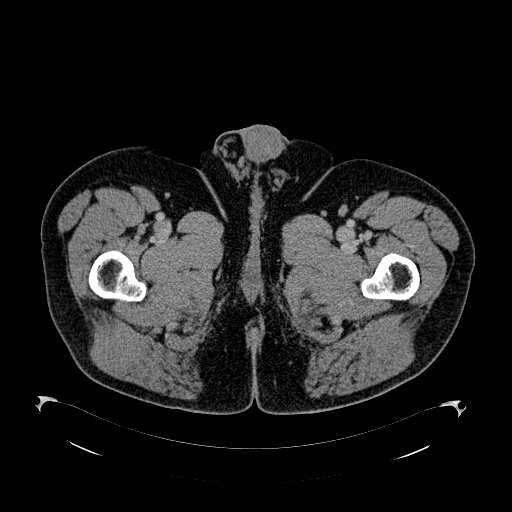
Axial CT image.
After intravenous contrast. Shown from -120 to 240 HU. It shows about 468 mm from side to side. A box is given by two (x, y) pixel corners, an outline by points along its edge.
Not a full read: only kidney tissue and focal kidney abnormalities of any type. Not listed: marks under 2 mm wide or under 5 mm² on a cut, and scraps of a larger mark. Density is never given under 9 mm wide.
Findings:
The slice lies below the level of the kidneys, by roughly 29 cm; no kidney tissue is cut.